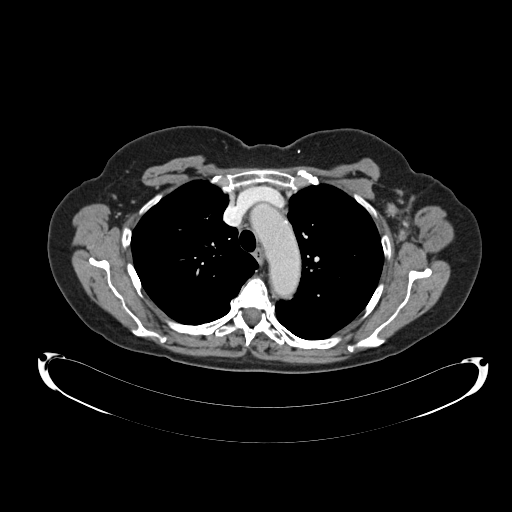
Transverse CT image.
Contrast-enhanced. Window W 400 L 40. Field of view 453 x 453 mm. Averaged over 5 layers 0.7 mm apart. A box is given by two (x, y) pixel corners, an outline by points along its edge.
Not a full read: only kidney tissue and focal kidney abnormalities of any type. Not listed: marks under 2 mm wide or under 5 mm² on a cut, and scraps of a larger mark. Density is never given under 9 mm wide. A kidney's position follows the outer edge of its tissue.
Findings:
This slice is roughly 20 cm above the level of the kidneys and shows no kidney.